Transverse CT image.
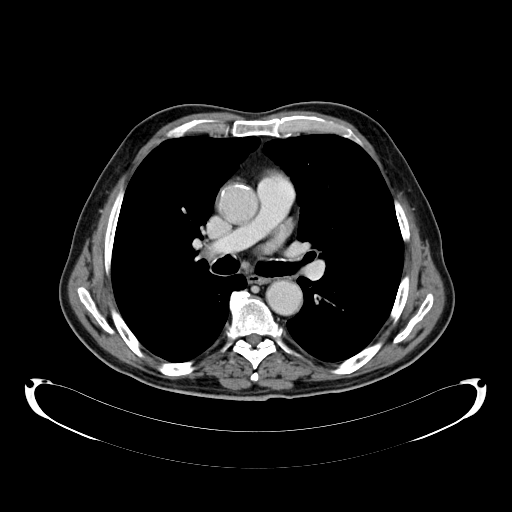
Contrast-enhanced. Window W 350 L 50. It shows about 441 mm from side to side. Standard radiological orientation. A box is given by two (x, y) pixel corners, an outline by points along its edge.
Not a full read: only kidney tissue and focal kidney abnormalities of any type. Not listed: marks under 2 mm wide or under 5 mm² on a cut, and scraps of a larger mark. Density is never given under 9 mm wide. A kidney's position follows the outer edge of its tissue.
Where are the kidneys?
This slice is about 14 cm above the level of the kidneys and shows no kidney.
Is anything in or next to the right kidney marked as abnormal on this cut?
No.
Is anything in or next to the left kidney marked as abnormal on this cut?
No.